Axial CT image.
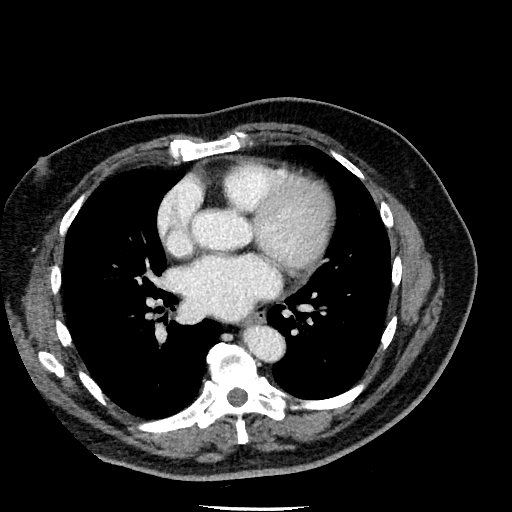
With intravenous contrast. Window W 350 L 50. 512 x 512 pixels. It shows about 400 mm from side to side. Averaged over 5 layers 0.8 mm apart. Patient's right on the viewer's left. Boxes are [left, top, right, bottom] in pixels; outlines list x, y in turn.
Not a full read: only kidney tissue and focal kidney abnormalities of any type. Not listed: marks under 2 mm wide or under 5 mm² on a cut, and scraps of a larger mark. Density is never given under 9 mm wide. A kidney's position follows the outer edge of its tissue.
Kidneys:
No kidney is on this slice, which lies about 9 cm above the level of the kidney.